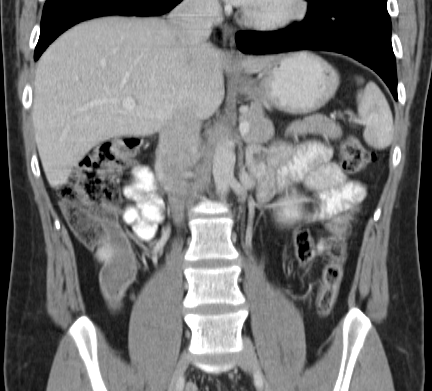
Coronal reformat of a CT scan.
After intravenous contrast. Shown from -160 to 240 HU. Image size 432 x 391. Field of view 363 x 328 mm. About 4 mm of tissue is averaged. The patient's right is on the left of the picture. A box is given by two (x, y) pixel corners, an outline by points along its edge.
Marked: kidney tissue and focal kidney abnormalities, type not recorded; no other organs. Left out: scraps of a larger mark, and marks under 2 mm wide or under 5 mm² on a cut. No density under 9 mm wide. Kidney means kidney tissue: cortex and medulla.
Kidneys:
The right kidney is not seen on this cut. Left kidney (274, 191)-(305, 227).
No focal lesion is recorded in the left kidney on this cut.